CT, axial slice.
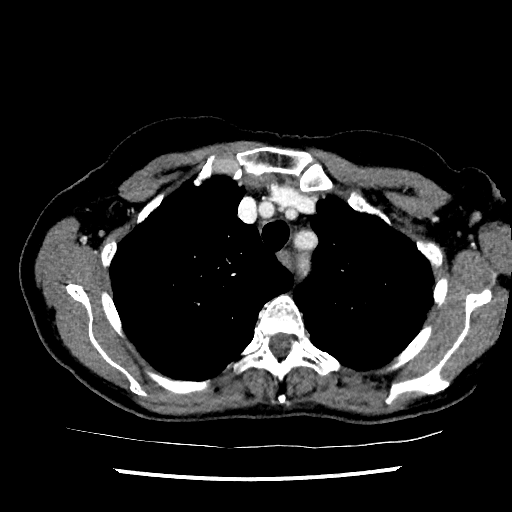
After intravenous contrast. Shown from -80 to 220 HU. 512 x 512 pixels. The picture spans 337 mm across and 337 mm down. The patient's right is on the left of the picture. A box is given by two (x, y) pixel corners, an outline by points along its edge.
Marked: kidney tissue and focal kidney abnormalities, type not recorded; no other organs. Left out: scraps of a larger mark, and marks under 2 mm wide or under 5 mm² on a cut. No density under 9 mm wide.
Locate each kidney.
The slice lies above the level of the kidneys, by roughly 22 cm; no kidney tissue is cut.
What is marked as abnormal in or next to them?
None.